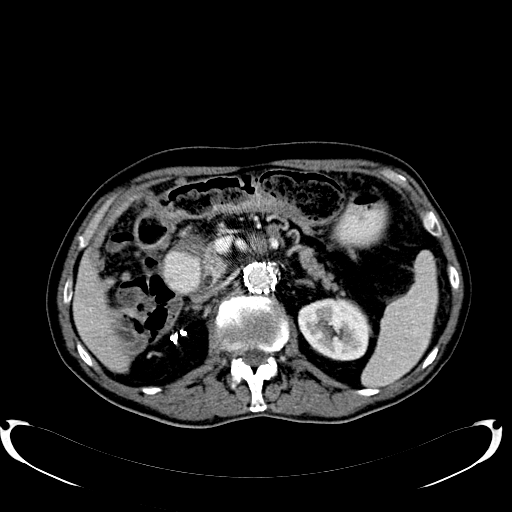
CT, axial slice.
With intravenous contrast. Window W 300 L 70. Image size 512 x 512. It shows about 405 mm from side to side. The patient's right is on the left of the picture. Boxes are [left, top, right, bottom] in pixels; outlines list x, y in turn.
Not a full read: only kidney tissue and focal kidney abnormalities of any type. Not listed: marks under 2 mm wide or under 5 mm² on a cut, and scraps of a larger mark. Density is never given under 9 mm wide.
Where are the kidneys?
The right kidney is absent. Left kidney tissue: [296, 298, 371, 362], at the level of its upper third.
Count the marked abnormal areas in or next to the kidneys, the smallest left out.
None.
The left kidney shows no marked focal abnormality here.